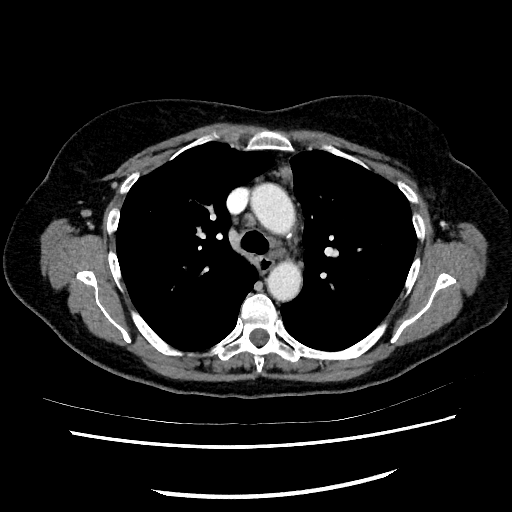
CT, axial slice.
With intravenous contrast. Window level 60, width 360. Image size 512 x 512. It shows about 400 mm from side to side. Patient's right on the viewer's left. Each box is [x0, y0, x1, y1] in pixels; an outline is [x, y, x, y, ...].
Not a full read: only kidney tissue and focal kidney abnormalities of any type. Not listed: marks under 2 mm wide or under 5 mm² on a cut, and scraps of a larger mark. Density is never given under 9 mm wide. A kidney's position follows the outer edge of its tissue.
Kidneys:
No kidney is on this slice, which lies about 16 cm above the level of the kidneys.